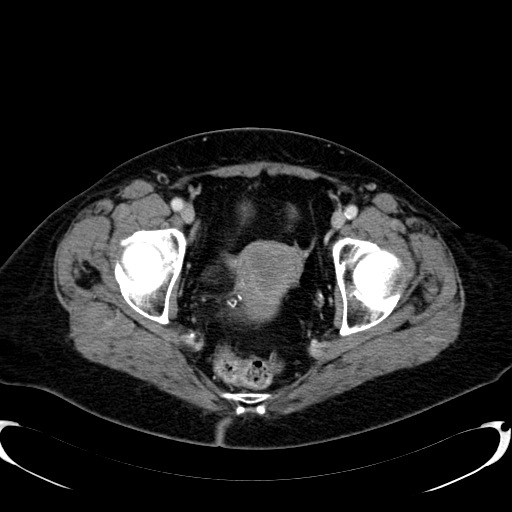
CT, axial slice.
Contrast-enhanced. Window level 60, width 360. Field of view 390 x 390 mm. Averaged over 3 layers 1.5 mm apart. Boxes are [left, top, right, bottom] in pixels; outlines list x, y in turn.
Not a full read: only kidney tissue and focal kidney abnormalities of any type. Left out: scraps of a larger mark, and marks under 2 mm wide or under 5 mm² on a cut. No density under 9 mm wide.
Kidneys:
This slice is about 15 cm below the level of the kidney and shows no kidney.